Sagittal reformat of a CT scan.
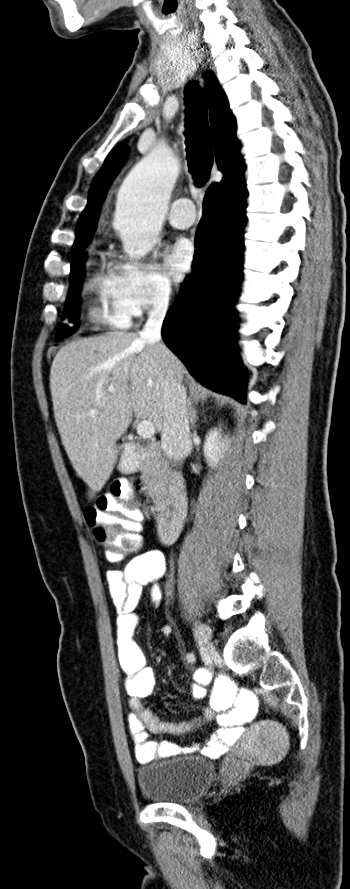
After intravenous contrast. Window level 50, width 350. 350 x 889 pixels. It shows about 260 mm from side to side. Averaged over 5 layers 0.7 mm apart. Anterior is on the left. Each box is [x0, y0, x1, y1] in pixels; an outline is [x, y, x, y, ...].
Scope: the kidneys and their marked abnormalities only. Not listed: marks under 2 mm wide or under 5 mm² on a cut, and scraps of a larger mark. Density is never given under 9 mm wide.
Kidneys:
Right kidney tissue: outline [213, 429, 219, 430, 222, 435, 226, 437, 226, 443, 224, 445, 223, 458, 218, 463, 210, 464, 207, 461, 204, 455, 204, 443, 207, 433].
The right kidney shows no marked abnormality here.